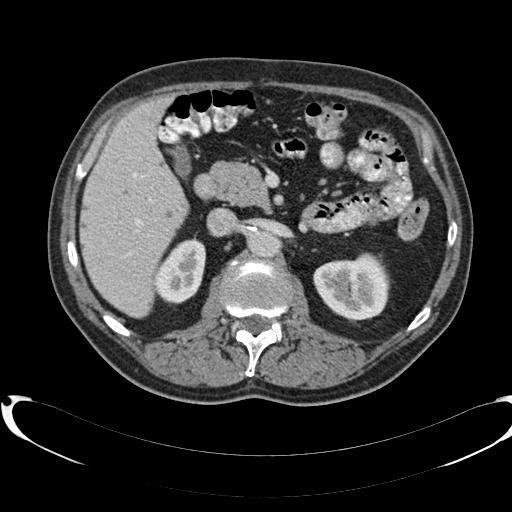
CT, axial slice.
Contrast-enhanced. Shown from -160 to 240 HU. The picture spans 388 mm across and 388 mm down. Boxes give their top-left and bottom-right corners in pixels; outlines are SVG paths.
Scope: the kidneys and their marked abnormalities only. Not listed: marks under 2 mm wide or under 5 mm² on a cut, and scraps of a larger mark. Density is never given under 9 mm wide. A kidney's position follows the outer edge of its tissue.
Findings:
Right kidney tissue: x1=154 y1=238 x2=208 y2=304; the slice crosses its upper pole. Left kidney x1=311 y1=251 x2=390 y2=322; the slice crosses its upper pole.
No focal abnormality is marked in either kidney on this image.